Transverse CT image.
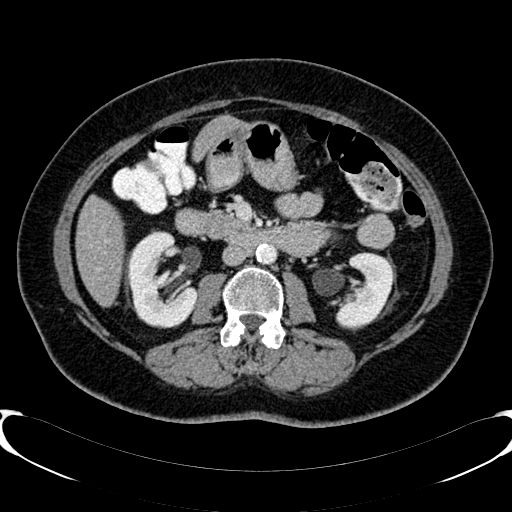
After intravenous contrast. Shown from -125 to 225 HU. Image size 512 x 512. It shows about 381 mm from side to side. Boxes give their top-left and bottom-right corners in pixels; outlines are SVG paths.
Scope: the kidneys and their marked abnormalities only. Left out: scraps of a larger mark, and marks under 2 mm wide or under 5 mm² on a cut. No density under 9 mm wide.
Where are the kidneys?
Right kidney x1=127 y1=230 x2=199 y2=329. Left kidney tissue: x1=333 y1=250 x2=395 y2=332, at the level of its middle third.
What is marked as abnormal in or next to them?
No lesion is recorded in the right kidney on this cut.